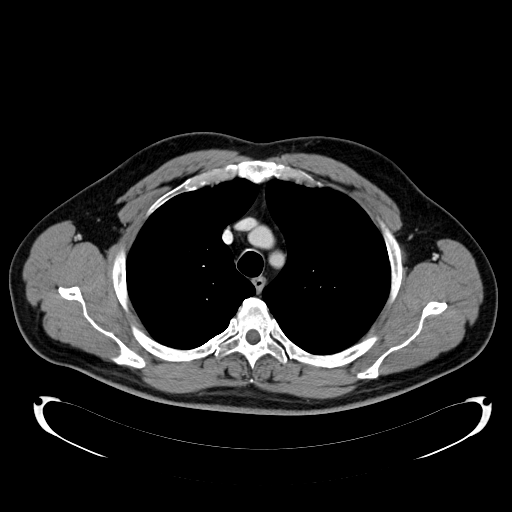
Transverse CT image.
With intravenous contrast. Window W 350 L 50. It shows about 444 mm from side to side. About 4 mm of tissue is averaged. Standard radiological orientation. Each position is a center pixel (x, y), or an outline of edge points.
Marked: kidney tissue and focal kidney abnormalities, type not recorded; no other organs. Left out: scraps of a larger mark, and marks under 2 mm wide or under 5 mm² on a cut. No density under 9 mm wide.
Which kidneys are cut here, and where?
This slice is roughly 23 cm above the level of the kidneys and shows no kidney.
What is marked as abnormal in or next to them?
None.